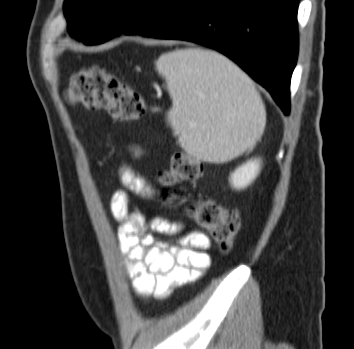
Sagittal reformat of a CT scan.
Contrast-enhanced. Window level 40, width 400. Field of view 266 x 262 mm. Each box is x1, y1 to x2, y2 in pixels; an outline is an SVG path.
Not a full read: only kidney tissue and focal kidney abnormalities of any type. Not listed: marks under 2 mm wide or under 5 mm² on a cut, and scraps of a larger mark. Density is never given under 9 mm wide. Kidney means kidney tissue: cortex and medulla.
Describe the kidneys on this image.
Left kidney tissue: outline M251 159H259L261 161V167L257 176L248 187L234 188L230 181V175L243 163Z.
No focal abnormality is marked in the left kidney on this image.